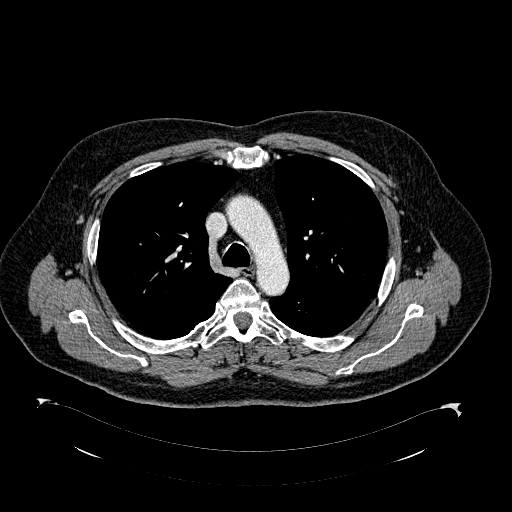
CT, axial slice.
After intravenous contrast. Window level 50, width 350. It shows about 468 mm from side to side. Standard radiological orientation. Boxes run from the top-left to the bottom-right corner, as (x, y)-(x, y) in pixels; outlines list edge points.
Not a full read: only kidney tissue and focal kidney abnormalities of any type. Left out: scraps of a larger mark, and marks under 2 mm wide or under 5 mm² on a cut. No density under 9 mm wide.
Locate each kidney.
This slice is about 18 cm above the level of the kidneys and shows no kidney.
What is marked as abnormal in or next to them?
None.